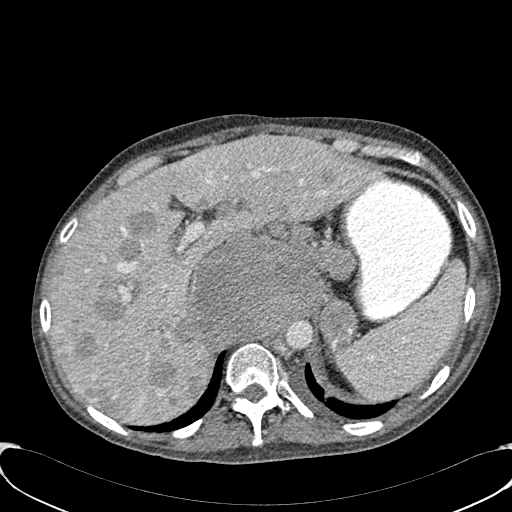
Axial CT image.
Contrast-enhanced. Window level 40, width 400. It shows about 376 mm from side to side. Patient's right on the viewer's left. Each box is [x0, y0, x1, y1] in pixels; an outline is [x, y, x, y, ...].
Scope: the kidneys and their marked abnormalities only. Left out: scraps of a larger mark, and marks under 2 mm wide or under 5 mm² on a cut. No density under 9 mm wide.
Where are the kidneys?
This slice is less than 3 cm above the level of the kidneys and shows no kidney.
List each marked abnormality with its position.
None.